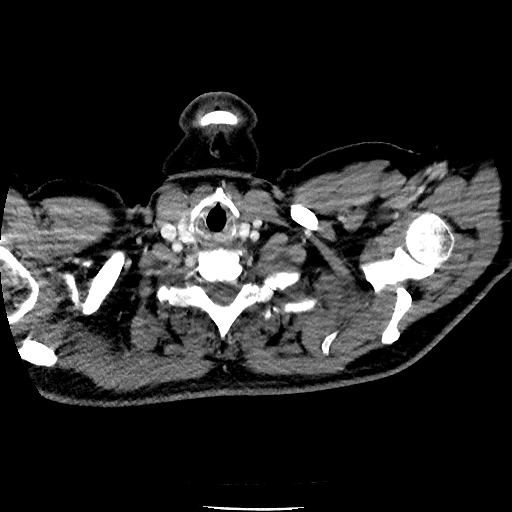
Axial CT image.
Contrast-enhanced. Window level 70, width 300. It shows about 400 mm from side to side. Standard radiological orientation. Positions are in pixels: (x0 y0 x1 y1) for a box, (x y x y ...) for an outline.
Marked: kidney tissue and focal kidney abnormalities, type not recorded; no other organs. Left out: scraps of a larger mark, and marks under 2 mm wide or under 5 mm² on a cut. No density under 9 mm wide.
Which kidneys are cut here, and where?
The slice lies above the level of the kidney, by about 25 cm; no kidney tissue is cut.
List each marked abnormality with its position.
None.